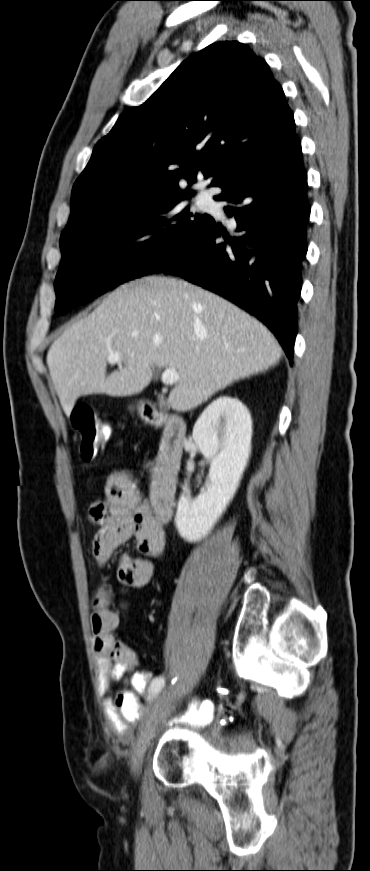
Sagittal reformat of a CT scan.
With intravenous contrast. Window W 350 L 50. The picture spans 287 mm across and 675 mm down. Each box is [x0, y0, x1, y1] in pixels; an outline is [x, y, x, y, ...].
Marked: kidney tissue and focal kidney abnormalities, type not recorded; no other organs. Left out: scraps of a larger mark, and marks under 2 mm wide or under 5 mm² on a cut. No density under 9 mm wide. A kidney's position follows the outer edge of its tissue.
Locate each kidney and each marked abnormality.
Right kidney tissue: outline [225, 396, 232, 397, 242, 404, 246, 405, 247, 409, 251, 414, 252, 436, 250, 455, 233, 497, 226, 506, 224, 511, 211, 528, 200, 539, 187, 540, 178, 531, 176, 527, 176, 512, 179, 497, 181, 495, 185, 495, 190, 499, 193, 499, 199, 495, 202, 495, 208, 485, 210, 473, 209, 462, 193, 438, 193, 428, 197, 420, 208, 405, 217, 398].
The right kidney shows no marked abnormality here.